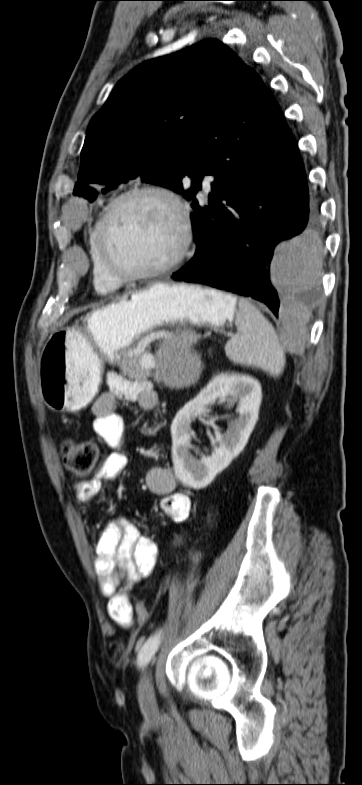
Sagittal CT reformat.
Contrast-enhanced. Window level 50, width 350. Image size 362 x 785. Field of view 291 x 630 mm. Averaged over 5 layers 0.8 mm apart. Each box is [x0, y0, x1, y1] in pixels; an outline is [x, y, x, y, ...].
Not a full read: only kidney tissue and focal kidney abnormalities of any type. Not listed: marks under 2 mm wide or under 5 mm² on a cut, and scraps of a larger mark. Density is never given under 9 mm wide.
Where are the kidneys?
Left kidney tissue: outline [222, 372, 247, 374, 255, 378, 262, 388, 262, 402, 259, 409, 257, 422, 244, 447, 244, 450, 208, 486, 201, 489, 193, 489, 188, 486, 184, 486, 177, 479, 173, 470, 173, 440, 171, 435, 172, 421, 177, 412, 182, 407, 190, 400, 193, 400, 206, 384].
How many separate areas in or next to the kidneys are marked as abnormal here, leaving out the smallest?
None.
No focal abnormality is marked in the left kidney on this image.